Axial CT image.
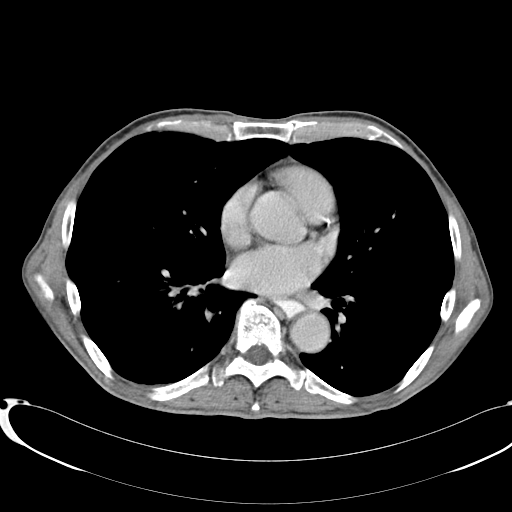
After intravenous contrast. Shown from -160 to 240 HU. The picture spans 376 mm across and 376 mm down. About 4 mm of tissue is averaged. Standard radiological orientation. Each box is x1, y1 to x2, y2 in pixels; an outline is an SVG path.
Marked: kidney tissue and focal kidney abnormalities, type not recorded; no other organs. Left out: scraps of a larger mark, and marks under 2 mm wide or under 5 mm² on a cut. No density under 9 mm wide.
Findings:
The slice lies above the level of the kidneys, by roughly 10 cm; no kidney tissue is cut.